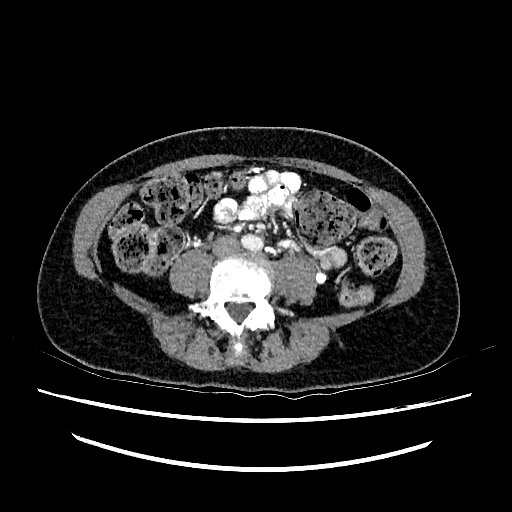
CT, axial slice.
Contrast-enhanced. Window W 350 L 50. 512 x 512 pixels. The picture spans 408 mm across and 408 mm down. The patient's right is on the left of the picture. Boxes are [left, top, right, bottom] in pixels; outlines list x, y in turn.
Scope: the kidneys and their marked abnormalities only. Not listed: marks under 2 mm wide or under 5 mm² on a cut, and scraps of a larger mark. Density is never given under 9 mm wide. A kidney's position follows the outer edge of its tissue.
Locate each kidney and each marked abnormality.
No kidney is on this slice, which lies less than 3 cm below the level of the kidneys.